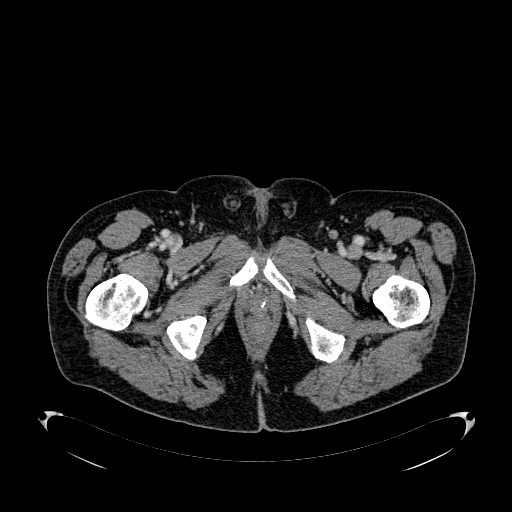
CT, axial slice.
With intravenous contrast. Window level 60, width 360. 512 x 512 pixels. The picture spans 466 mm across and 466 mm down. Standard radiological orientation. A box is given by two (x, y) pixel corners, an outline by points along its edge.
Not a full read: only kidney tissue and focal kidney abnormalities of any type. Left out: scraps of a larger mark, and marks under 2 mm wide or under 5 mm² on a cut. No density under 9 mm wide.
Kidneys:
The slice lies below the level of the kidneys, by roughly 25 cm; no kidney tissue is cut.